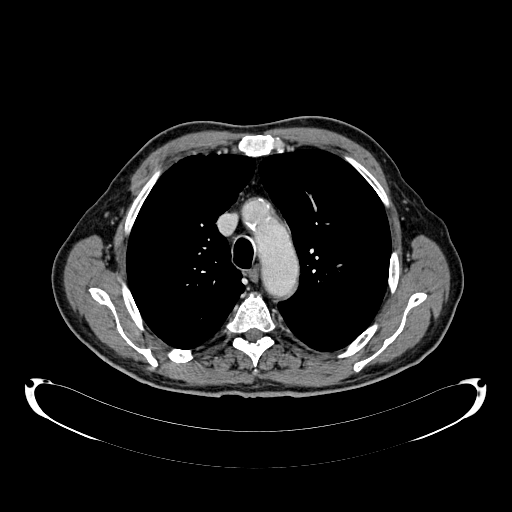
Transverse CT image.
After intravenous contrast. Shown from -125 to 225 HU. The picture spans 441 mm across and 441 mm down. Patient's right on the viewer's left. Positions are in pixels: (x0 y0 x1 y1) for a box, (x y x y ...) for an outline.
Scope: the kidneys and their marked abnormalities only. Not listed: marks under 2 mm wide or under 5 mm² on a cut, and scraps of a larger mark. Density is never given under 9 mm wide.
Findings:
This slice is about 19 cm above the level of the kidneys and shows no kidney.